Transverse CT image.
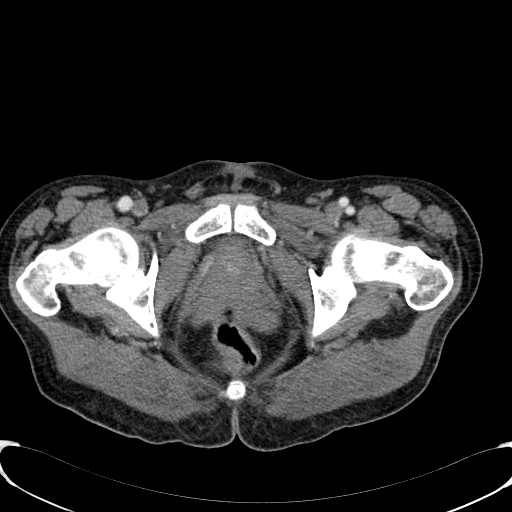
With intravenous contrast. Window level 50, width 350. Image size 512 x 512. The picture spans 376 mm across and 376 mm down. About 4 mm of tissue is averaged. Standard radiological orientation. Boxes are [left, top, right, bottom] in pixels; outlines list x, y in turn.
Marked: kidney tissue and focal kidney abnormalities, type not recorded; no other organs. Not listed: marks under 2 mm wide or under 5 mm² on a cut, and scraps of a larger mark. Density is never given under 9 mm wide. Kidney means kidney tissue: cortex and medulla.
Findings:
This slice is roughly 18 cm below the level of the kidneys and shows no kidney.